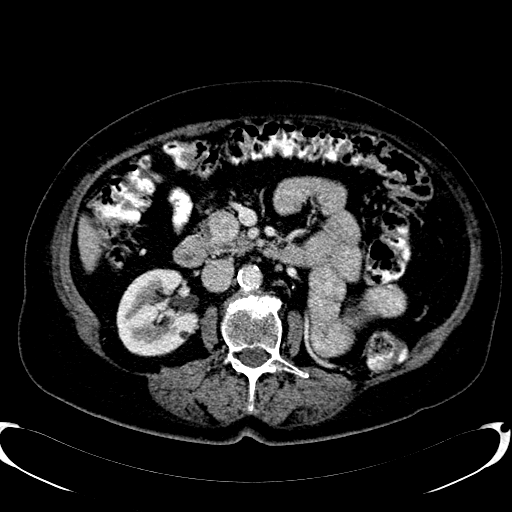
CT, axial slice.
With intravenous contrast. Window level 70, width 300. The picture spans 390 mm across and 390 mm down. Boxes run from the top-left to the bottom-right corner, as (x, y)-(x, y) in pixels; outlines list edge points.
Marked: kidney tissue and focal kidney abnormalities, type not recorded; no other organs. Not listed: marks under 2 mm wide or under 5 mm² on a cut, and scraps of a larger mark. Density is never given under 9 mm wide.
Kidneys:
The right renal parenchyma is at (115, 267)-(200, 358); the slice crosses its interpolar region. The left kidney is absent.
[{"finding": "focal lesion", "kidney": "right", "site": "posteromedial part", "size": "0.8 x 0.7 cm", "location": "(178, 329)-(190, 341)"}]